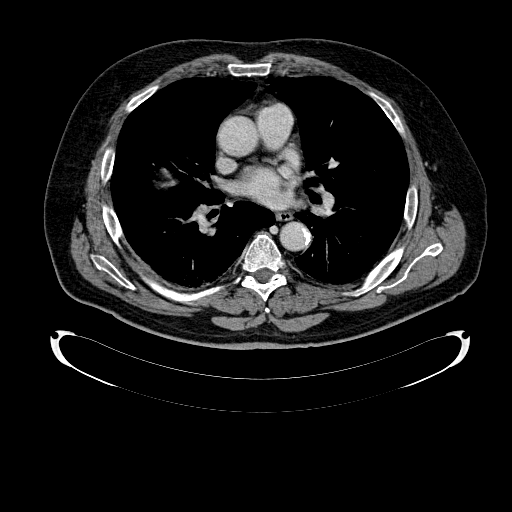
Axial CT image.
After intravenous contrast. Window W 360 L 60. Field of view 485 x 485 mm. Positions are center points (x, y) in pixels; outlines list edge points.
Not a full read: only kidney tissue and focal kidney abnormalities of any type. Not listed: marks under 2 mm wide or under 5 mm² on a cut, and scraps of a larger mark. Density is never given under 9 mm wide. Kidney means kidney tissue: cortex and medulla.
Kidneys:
This slice is about 13 cm above the level of the kidneys and shows no kidney.